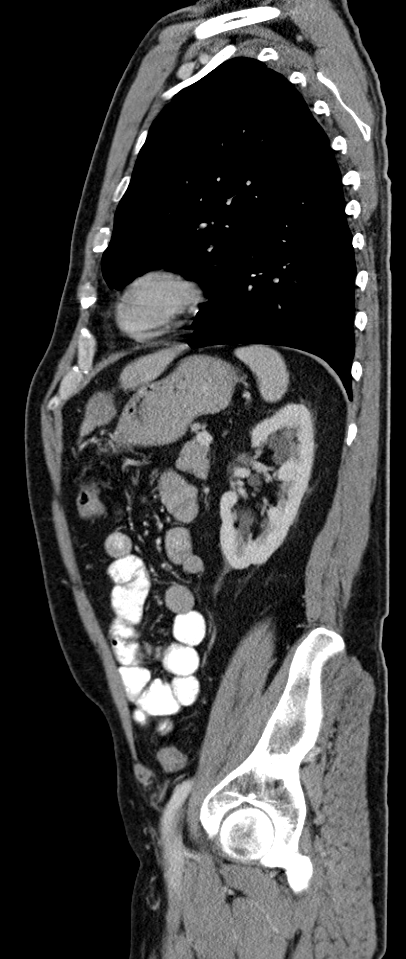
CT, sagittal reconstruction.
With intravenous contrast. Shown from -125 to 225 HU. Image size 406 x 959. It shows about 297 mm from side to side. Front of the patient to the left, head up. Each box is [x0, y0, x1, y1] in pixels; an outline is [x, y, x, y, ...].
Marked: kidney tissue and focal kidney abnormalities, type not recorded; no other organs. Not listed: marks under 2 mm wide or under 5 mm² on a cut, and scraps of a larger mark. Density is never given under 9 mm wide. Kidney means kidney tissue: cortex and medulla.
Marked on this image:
Left kidney tissue: in two parts, outline [292, 403, 304, 404, 312, 415, 313, 440, 315, 444, 315, 450, 307, 490, 298, 508, 296, 518, 287, 532, 285, 539, 271, 555, 270, 558, 261, 565, 251, 565, 248, 568, 241, 570, 233, 569, 226, 561, 222, 553, 222, 549, 220, 547, 220, 528, 222, 526, 222, 519, 220, 517, 220, 501, 226, 492, 230, 490, 234, 491, 237, 496, 237, 501, 234, 506, 234, 527, 242, 532, 242, 535, 245, 540, 256, 539, 267, 527, 268, 513, 270, 509, 278, 503, 279, 497, 282, 492, 281, 483, 278, 480, 277, 476, 278, 470, 293, 453, 297, 445, 297, 439, 295, 436, 288, 435, 285, 431, 282, 431, 260, 446, 253, 447, 252, 431, 260, 422, 271, 417, 280, 409] and [231, 464, 251, 479].
Area marked in the left renal sinus, at [237, 512, 244, 518]; seen only at its margin on this cut; as with every area marked in the sinus, lesion and collecting system are not told apart. Marked area at the sinus of the left kidney, at [245, 474, 259, 483].